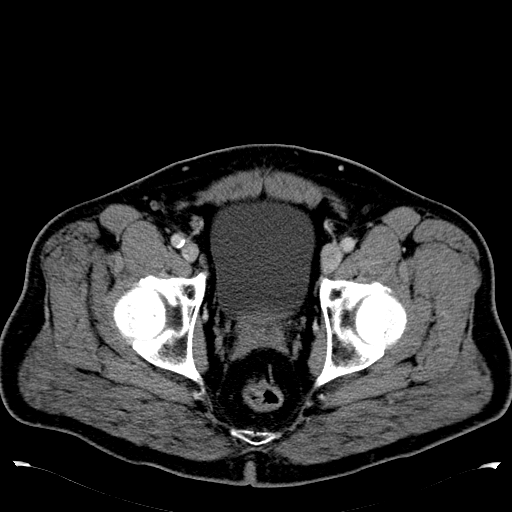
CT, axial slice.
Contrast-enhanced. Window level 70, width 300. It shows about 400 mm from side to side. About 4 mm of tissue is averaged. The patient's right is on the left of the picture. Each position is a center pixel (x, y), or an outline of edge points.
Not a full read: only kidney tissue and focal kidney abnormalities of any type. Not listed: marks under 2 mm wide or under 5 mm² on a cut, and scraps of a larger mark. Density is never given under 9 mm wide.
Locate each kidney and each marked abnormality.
This slice is about 16 cm below the level of the kidneys and shows no kidney.